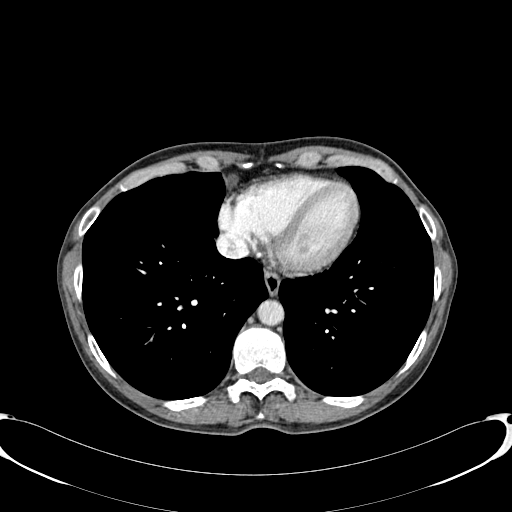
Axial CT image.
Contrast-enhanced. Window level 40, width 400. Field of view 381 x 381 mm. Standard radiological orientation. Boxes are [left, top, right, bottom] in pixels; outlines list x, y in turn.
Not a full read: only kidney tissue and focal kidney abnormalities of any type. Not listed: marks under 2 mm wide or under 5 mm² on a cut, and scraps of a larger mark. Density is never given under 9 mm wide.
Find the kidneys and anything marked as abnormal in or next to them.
The slice lies above the level of the kidneys, by roughly 6 cm; no kidney tissue is cut.